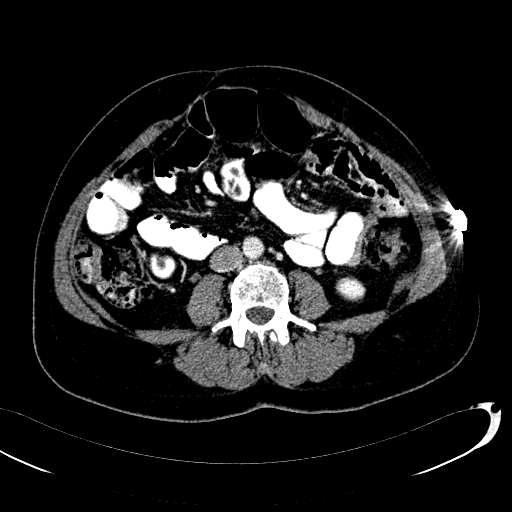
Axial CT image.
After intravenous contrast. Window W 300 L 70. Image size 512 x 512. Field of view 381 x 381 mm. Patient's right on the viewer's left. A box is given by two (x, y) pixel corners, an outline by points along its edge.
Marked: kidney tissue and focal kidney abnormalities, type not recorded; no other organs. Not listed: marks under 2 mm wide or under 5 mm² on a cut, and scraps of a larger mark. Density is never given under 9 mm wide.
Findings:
The right kidney is not seen on this cut. Left kidney tissue: (334, 276)-(368, 302), at the level of its lower pole.
The left kidney shows no marked focal abnormality here.